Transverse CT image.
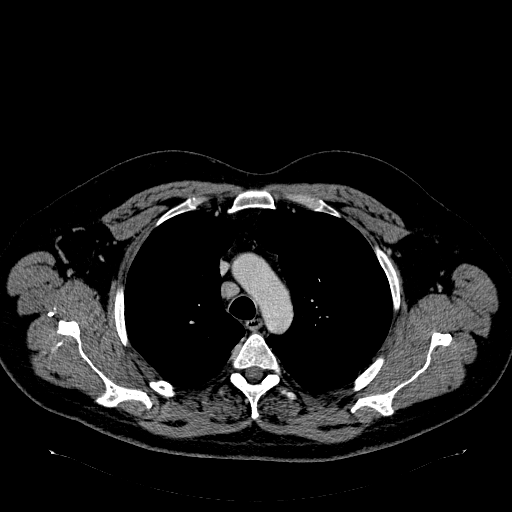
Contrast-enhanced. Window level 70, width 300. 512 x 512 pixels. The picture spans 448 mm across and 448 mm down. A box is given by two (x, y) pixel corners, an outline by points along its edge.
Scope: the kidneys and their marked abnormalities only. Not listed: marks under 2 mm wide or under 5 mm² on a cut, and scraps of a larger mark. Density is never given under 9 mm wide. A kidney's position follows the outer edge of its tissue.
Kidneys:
The slice lies above the level of the kidneys, by about 22 cm; no kidney tissue is cut.